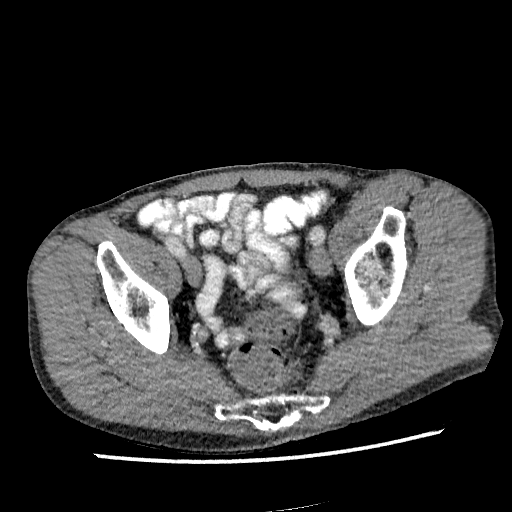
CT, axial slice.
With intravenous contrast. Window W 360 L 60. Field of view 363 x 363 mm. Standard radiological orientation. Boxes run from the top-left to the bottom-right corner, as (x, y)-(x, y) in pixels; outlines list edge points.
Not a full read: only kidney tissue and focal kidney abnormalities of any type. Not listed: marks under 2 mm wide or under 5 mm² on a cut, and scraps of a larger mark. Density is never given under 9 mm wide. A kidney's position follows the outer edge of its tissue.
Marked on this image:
The slice lies below the level of the kidneys, by about 11 cm; no kidney tissue is cut.